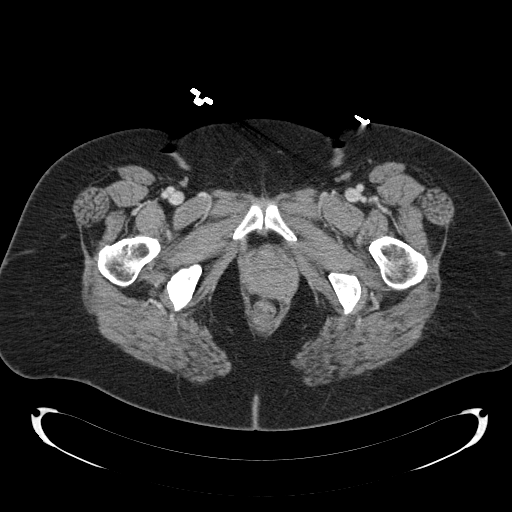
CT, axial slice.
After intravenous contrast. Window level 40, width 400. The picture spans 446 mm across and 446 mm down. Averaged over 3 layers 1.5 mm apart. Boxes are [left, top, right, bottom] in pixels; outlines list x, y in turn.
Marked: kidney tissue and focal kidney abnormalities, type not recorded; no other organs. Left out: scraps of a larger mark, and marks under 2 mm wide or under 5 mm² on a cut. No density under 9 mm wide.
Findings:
No kidney is on this slice, which lies about 19 cm below the level of the kidneys.